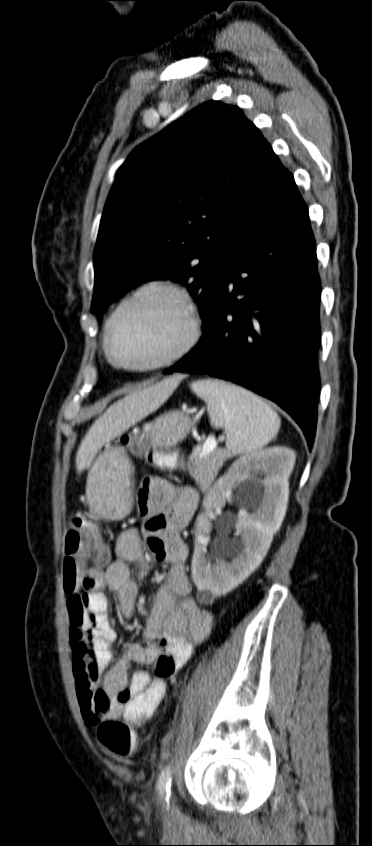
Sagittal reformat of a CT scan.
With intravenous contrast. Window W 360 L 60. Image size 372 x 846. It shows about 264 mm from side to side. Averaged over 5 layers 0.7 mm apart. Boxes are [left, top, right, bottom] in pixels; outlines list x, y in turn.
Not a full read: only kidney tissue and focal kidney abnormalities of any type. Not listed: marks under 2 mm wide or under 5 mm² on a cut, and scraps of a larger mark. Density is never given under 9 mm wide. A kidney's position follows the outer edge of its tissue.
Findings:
Left kidney tissue: outline [274, 446, 289, 447, 296, 453, 296, 463, 294, 465, 290, 477, 290, 495, 283, 522, 281, 524, 279, 531, 273, 538, 266, 556, 256, 570, 240, 586, 228, 594, 215, 598, 209, 590, 198, 590, 194, 584, 191, 574, 191, 564, 195, 545, 194, 530, 197, 518, 202, 510, 203, 501, 207, 493, 212, 489, 214, 483, 223, 478, 231, 465, 235, 461, 237, 461, 242, 455, 249, 455, 253, 451].
- Lesion of the left kidney, anterior lower pole, 13 x 12 mm, at [196, 588, 215, 606]; average density 20 HU, lower than the kidney tissue beside it (about 105 HU).